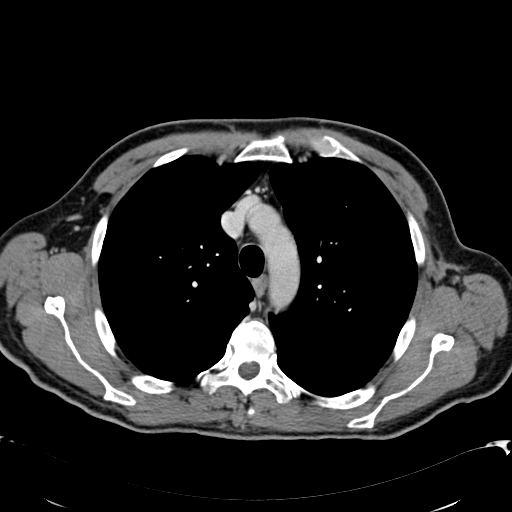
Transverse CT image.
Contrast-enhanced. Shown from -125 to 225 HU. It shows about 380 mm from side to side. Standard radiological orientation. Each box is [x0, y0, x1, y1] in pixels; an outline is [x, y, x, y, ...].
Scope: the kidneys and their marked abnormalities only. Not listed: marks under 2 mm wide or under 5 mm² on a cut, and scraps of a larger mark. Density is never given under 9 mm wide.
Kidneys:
This slice is about 18 cm above the level of the kidneys and shows no kidney.